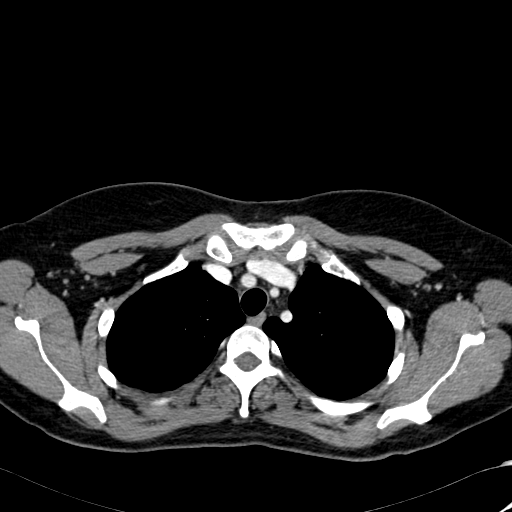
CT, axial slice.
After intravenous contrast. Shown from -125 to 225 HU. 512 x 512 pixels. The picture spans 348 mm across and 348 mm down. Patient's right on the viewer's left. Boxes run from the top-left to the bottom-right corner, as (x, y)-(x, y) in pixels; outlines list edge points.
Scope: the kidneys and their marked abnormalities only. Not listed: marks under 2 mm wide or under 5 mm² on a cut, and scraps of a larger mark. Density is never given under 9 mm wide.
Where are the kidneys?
The slice lies above the level of the kidneys, by roughly 21 cm; no kidney tissue is cut.
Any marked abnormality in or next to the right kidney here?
No.
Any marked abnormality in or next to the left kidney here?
No.